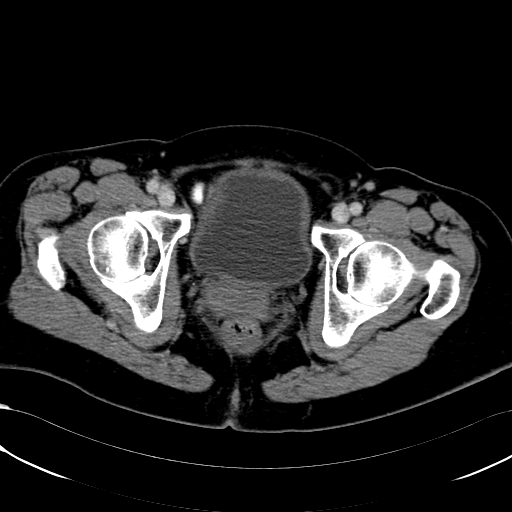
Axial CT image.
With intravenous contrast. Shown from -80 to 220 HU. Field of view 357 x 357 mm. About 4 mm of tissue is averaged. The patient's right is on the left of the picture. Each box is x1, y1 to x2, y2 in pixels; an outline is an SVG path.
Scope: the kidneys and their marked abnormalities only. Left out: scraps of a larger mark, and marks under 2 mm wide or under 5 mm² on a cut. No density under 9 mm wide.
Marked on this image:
The slice lies below the level of the kidneys, by roughly 13 cm; no kidney tissue is cut.